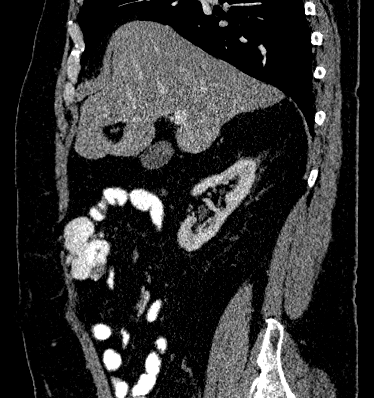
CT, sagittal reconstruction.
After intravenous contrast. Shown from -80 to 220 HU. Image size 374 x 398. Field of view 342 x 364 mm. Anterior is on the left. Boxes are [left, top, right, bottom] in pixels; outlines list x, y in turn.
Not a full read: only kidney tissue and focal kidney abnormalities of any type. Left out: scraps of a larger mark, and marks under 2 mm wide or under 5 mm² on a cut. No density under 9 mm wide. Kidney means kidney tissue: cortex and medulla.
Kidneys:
Right kidney tissue: [176, 155, 258, 254].
No focal abnormality is marked in the right kidney on this image.